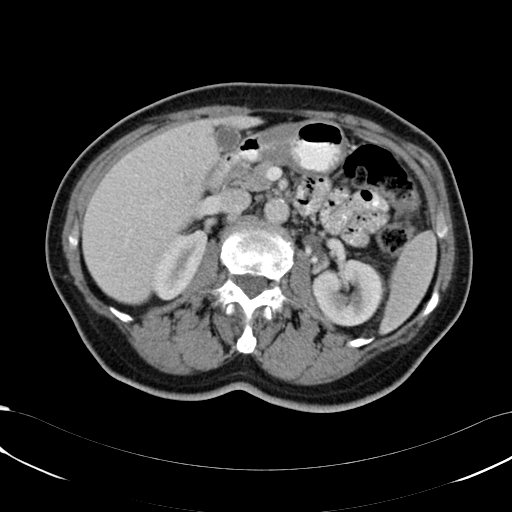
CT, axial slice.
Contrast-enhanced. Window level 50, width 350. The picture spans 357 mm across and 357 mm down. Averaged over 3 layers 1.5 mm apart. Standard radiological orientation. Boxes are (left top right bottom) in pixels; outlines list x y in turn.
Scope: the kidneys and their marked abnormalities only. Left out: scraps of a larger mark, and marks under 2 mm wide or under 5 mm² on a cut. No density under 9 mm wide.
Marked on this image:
The right renal parenchyma is at (150 229 209 302); the slice crosses its upper third. The left renal parenchyma is at (312 258 385 328), at the level of its upper third.
No lesion is recorded in the right kidney on this cut.